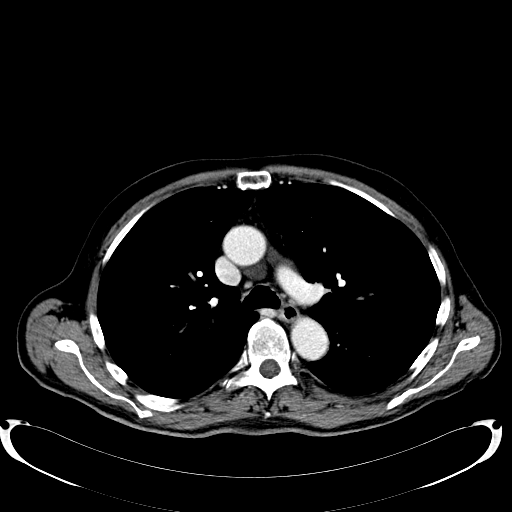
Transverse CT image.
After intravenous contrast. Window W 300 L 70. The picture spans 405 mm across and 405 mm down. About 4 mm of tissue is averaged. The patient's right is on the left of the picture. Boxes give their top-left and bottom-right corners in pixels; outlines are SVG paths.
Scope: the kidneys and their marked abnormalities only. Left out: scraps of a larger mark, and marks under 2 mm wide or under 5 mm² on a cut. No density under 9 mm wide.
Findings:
The slice lies above the level of the kidney, by about 19 cm; no kidney tissue is cut.